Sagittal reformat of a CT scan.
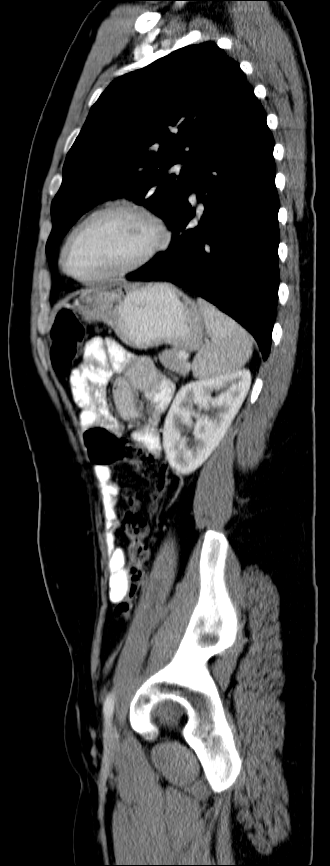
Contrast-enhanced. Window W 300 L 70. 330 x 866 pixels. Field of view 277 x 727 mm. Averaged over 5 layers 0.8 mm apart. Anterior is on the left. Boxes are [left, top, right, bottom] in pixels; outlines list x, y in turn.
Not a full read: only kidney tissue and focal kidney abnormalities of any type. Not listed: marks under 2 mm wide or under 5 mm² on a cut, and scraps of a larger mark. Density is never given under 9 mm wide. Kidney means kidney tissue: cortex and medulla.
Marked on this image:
Left kidney [160, 368, 253, 479].
The left kidney shows no marked lesion here.